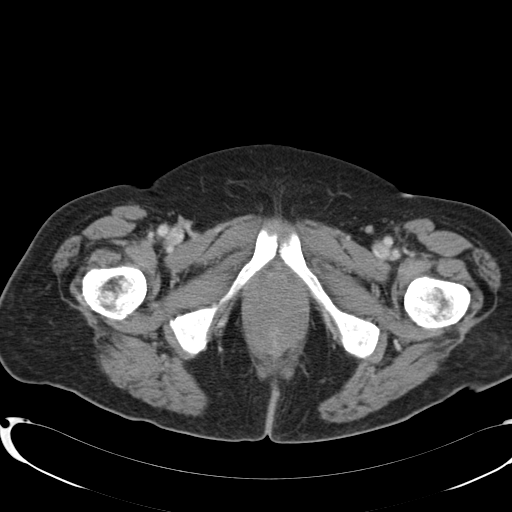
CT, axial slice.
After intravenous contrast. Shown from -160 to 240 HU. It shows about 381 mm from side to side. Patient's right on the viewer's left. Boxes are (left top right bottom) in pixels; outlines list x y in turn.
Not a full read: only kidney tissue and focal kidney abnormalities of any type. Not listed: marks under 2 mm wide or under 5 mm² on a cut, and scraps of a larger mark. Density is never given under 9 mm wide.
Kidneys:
This slice is about 20 cm below the level of the kidneys and shows no kidney.